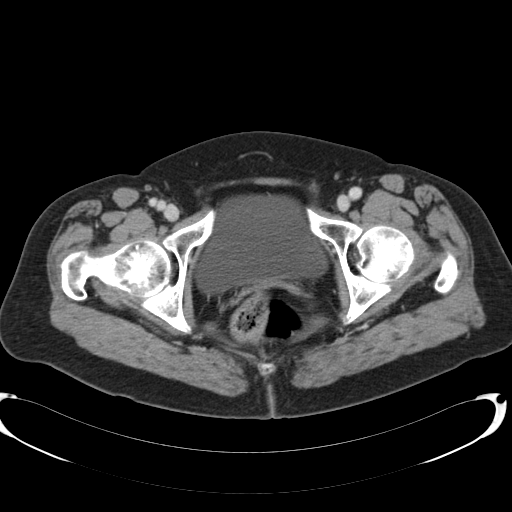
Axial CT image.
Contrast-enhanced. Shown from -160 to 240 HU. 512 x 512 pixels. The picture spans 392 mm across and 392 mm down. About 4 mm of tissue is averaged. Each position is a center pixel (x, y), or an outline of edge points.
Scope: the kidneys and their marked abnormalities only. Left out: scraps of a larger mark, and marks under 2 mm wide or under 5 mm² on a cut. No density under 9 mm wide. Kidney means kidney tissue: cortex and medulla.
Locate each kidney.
This slice is about 17 cm below the level of the kidneys and shows no kidney.
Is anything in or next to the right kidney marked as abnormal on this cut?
No.
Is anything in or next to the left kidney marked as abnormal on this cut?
No.